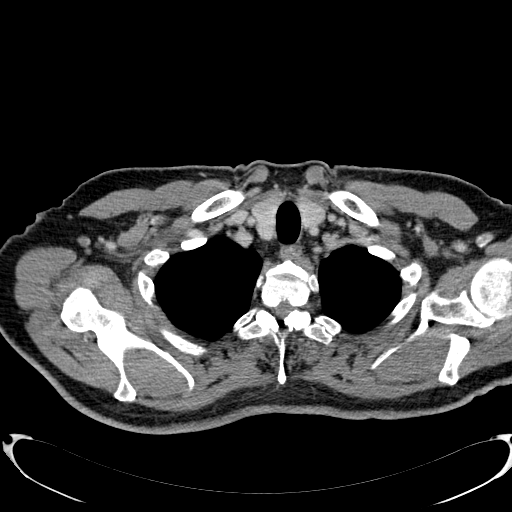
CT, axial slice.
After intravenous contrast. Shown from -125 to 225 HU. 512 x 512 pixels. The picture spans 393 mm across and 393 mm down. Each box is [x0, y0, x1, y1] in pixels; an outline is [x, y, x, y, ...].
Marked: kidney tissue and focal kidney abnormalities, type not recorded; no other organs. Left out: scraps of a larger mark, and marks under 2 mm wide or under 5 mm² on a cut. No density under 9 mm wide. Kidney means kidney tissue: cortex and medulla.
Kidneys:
The slice lies above the level of the kidneys, by roughly 27 cm; no kidney tissue is cut.